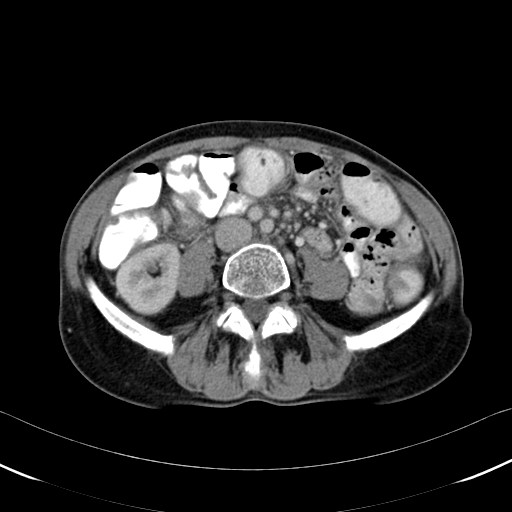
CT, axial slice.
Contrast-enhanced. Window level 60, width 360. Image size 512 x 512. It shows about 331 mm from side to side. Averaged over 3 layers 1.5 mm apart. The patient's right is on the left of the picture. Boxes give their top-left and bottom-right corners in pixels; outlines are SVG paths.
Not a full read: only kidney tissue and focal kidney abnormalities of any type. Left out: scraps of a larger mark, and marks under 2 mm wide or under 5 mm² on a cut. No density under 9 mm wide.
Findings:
Right kidney tissue: outline M157 243H170L178 247L179 286L176 290L175 295L173 296V299L170 301L169 305L166 308H163L161 311L158 312L138 311L137 309L131 308L118 294V290L114 286V280L116 279V275L121 270L122 266L133 255L137 254L144 247L151 246Z, cut through its lower pole. The left kidney is not seen on this cut.
The right kidney shows no marked abnormality here.